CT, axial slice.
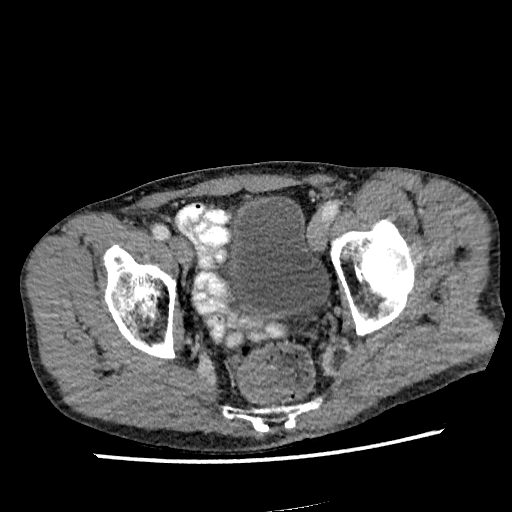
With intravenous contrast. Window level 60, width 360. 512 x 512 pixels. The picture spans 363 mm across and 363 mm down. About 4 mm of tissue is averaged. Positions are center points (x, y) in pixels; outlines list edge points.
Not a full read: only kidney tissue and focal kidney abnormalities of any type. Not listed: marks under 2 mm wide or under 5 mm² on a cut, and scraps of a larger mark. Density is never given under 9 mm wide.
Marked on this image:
This slice is about 12 cm below the level of the kidneys and shows no kidney.